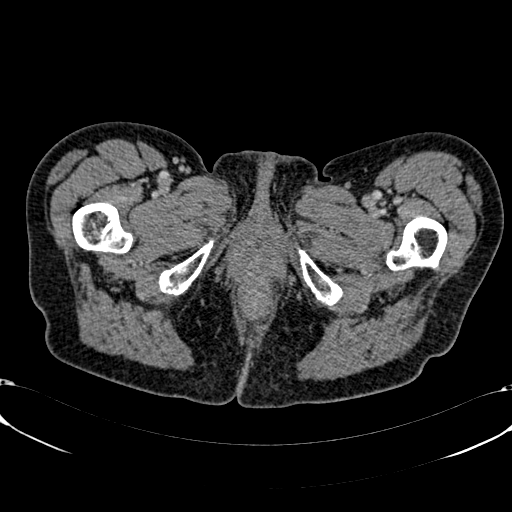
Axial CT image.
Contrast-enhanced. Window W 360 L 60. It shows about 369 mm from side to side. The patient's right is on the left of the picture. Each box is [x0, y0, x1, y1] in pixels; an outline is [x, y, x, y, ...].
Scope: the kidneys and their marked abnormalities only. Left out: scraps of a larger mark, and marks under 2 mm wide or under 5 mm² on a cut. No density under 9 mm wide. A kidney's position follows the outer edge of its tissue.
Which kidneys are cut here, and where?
No kidney is on this slice, which lies roughly 22 cm below the level of the kidneys.
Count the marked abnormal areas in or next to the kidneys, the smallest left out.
None.